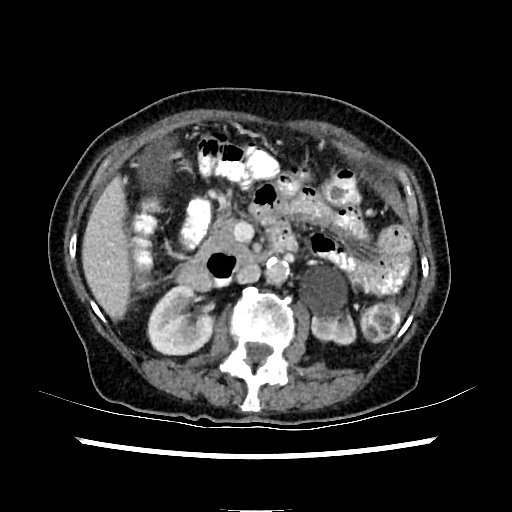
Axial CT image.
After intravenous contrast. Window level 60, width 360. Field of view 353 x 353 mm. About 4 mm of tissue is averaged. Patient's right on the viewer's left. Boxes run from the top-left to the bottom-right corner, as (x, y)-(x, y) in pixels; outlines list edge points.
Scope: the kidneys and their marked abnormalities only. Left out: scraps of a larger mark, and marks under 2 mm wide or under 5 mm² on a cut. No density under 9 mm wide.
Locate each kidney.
Right kidney (146, 283)-(216, 356), at the level of its middle third. Left kidney (309, 309)-(358, 346), at the level of its middle third.
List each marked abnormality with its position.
No abnormality is recorded in either kidney on this cut.